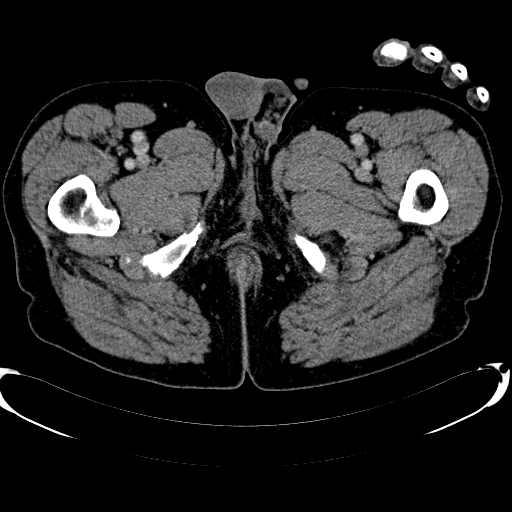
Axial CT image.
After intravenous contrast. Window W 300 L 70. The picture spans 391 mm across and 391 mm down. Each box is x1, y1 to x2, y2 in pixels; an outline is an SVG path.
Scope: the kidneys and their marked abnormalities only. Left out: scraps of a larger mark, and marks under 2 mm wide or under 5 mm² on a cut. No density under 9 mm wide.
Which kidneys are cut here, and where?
No kidney is on this slice, which lies about 25 cm below the level of the kidneys.
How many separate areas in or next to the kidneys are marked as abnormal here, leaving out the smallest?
None.